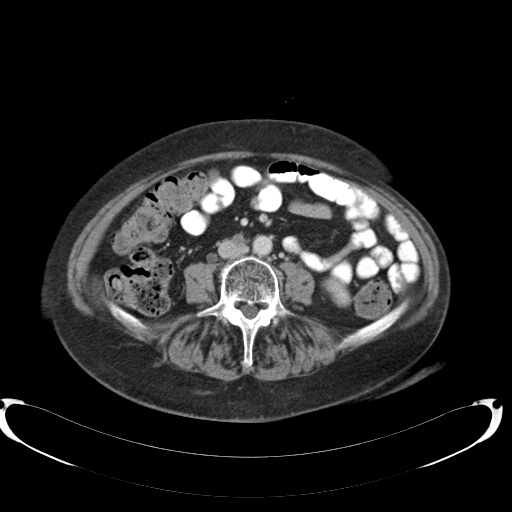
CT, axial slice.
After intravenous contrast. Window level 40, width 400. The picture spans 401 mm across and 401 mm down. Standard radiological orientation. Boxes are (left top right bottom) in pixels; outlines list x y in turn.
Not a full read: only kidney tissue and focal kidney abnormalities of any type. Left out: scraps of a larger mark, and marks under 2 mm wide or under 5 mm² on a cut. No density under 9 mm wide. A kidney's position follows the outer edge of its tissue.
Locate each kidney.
The right kidney is not seen on this cut. Left kidney tissue: outline (326 280 335 281 341 289 344 291 349 292 350 296 349 304 340 305 337 304 332 299 331 295 329 294 326 290 326 288 324 287 324 281); the slice crosses its lower third.
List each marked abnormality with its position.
No focal abnormality is marked in the left kidney on this image.